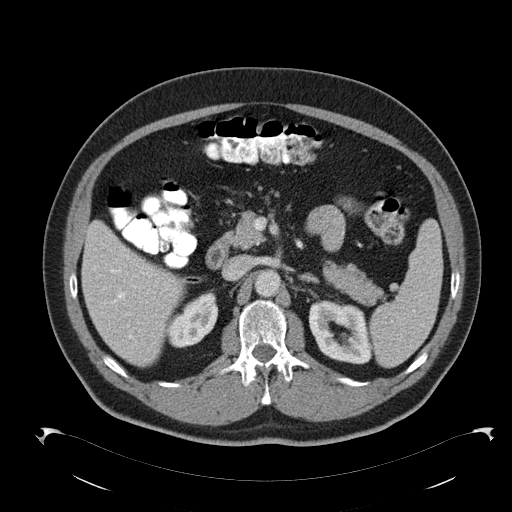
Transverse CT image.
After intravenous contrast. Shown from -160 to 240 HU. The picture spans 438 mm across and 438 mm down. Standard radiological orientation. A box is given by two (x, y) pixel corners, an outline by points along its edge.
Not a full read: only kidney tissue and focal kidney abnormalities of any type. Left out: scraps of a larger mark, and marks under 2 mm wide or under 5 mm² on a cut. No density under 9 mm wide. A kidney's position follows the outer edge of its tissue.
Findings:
Right kidney tissue: outline (207, 293) (214, 294) (216, 298) (216, 307) (218, 307) (218, 316) (215, 321) (214, 327) (210, 332) (205, 334) (198, 343) (192, 345) (185, 345) (183, 347) (172, 347) (175, 345) (170, 341) (170, 327) (172, 320) (183, 313) (190, 302) (194, 302), cut through its upper pole. Left kidney tissue: outline (319, 302) (331, 302) (340, 306) (355, 306) (362, 311) (365, 318) (366, 333) (368, 337) (368, 345) (370, 348) (370, 358) (366, 363) (363, 365) (357, 365) (351, 362) (342, 362) (339, 360) (335, 360) (320, 349) (317, 345) (317, 341) (313, 335) (309, 324) (310, 307) (313, 304).
No focal abnormality is marked in either kidney on this image.